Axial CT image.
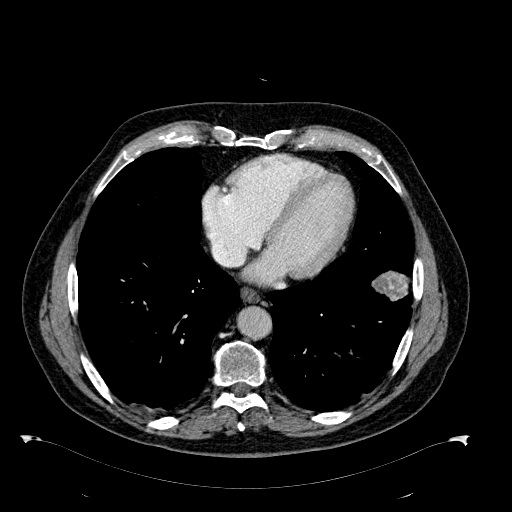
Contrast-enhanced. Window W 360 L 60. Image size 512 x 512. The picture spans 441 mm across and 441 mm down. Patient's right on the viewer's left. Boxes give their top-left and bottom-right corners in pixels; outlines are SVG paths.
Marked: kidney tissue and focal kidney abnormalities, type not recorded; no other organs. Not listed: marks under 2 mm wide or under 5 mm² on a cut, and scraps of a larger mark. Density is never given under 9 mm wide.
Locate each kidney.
The slice lies above the level of the kidneys, by roughly 6 cm; no kidney tissue is cut.
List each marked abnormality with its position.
None.